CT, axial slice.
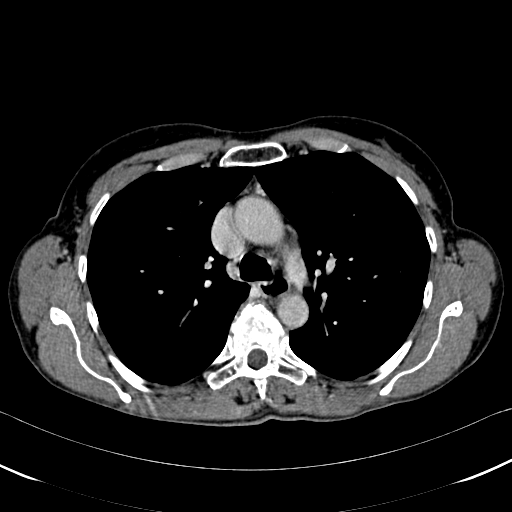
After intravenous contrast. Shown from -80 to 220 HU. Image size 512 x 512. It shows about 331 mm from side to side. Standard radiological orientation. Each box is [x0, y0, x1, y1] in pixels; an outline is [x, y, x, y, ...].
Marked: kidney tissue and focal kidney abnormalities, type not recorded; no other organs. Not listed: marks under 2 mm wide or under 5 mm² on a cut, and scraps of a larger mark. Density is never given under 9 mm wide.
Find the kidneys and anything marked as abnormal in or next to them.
The slice lies above the level of the kidneys, by about 17 cm; no kidney tissue is cut.